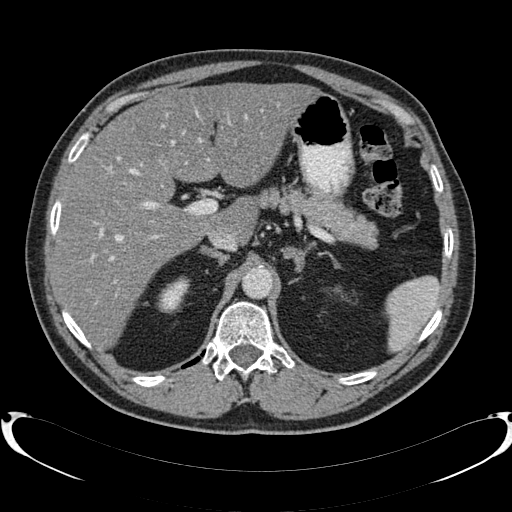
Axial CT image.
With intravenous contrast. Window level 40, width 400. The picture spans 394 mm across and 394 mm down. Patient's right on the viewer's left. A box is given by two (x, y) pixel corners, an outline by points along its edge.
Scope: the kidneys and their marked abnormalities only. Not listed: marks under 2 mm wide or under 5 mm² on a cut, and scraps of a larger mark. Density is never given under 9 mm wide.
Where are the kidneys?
Right kidney tissue: (156, 276)-(190, 315), at the level of its upper pole. This cut lies at the very end of the left kidney.
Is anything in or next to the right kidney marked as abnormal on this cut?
No. No focal lesion is recorded in the right kidney on this cut.
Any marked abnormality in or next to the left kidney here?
No.